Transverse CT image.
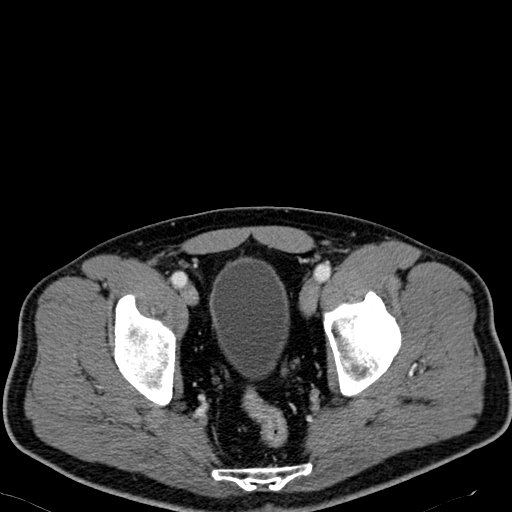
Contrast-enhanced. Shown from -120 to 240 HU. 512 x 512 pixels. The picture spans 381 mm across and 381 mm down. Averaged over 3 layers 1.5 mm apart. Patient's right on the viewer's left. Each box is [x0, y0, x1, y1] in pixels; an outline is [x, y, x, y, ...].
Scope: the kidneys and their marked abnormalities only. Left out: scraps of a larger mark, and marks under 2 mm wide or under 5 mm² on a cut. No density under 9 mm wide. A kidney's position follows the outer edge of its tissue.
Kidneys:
No kidney is on this slice, which lies about 16 cm below the level of the kidneys.